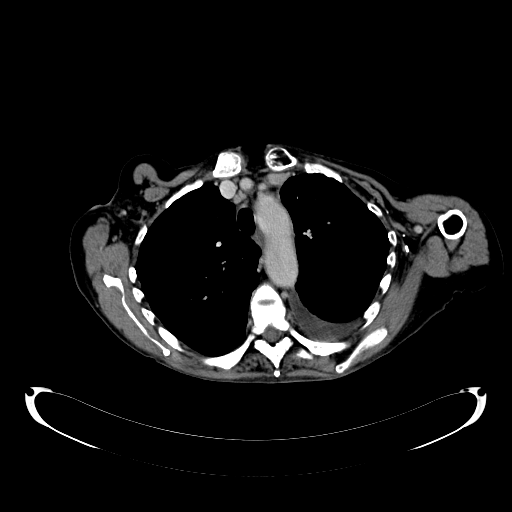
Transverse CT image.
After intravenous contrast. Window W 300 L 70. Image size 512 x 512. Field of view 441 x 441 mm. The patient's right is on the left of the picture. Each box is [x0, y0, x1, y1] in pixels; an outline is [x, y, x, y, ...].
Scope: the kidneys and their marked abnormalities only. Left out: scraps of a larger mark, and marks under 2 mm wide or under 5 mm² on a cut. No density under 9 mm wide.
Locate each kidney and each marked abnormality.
The slice lies above the level of the kidneys, by roughly 16 cm; no kidney tissue is cut.